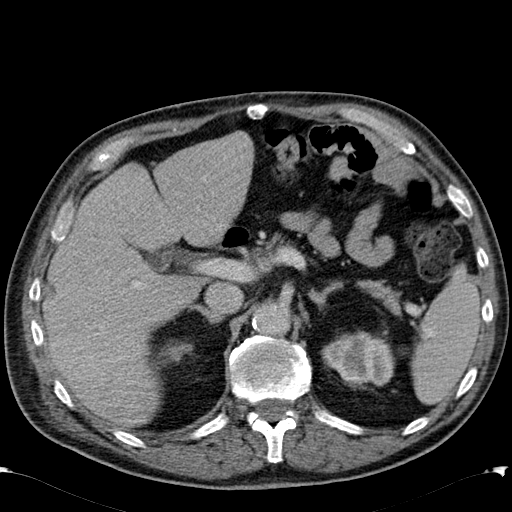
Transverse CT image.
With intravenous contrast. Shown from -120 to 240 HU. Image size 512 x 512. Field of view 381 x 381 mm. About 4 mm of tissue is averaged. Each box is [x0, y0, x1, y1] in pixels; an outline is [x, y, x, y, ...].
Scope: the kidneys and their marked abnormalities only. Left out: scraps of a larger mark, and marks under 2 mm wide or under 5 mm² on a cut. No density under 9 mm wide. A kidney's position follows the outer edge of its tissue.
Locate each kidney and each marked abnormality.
Right kidney tissue: outline [181, 344, 191, 345, 193, 347, 193, 352, 190, 354, 186, 353, 182, 360, 177, 362, 169, 357, 168, 348, 174, 345, 180, 345], at the level of its upper pole. Left kidney tissue: outline [358, 333, 368, 333, 373, 337, 384, 340, 386, 342, 390, 350, 389, 351, 391, 359, 393, 361, 393, 375, 389, 382, 379, 386, 372, 384, 368, 380, 363, 385, 348, 384, 343, 380, 335, 369, 325, 362, 323, 358, 323, 349, 327, 344, 334, 340, 350, 337], at the level of its upper pole.
Focal lesion of the left kidney, lateral part, 10 x 9 mm, at [396, 344, 410, 358]; about -20 HU inside, lower than the kidney tissue beside it (about 80 HU).
The right kidney shows no marked focal lesion here.